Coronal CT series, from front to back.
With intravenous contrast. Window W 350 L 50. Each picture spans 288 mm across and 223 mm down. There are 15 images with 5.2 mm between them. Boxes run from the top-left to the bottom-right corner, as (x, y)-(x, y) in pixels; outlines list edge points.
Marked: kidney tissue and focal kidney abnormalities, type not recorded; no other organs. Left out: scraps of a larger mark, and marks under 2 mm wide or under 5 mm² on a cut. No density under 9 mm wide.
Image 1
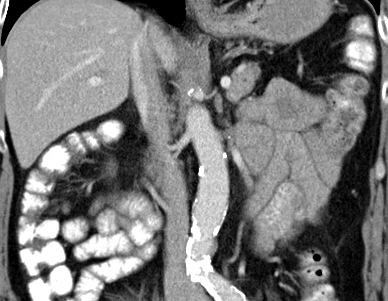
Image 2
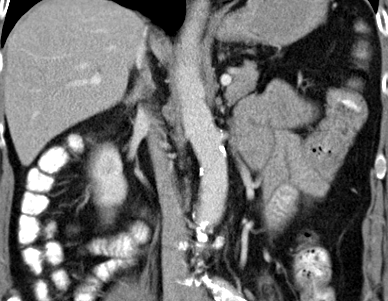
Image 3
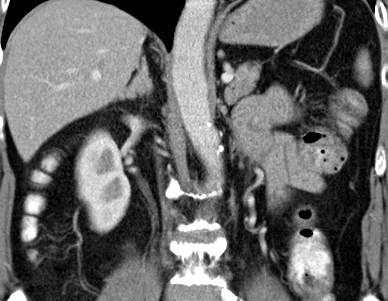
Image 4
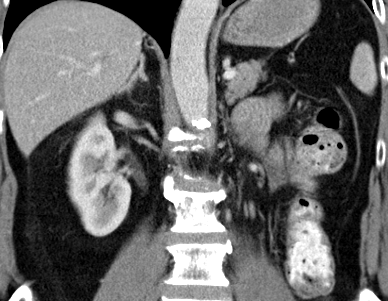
The right kidney comes into view on image 2. On image 4, right kidney (67, 114)-(133, 239). No abnormality is marked on images 1 to 4.
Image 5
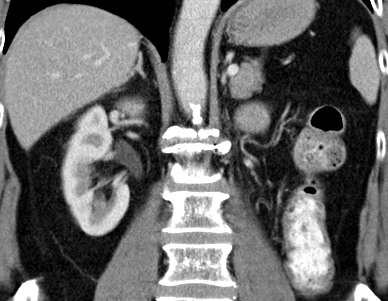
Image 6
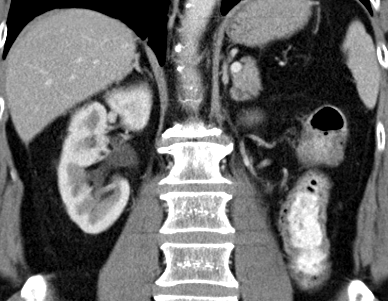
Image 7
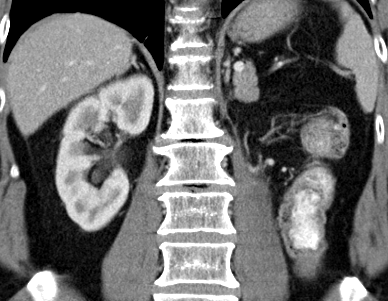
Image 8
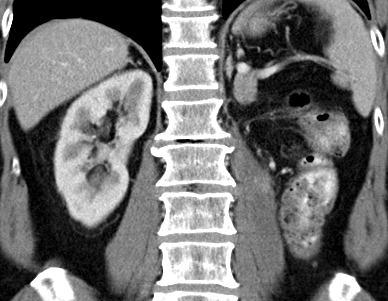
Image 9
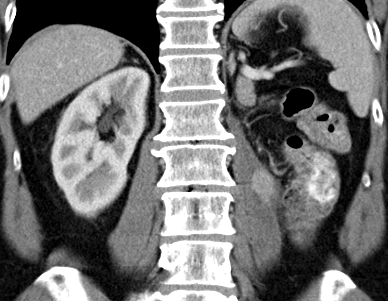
No abnormality is marked on images 5 to 9.
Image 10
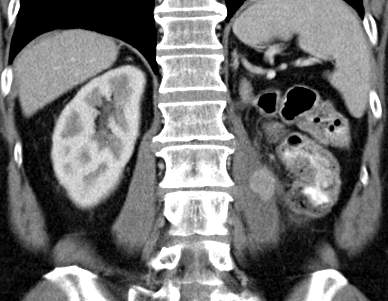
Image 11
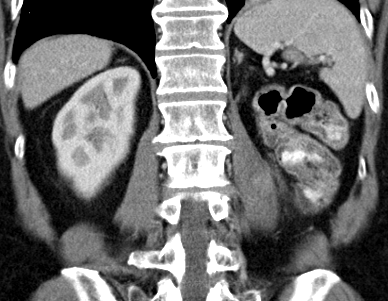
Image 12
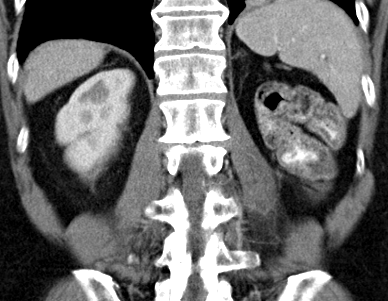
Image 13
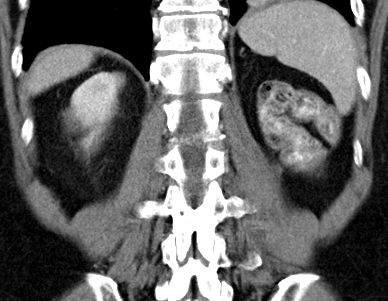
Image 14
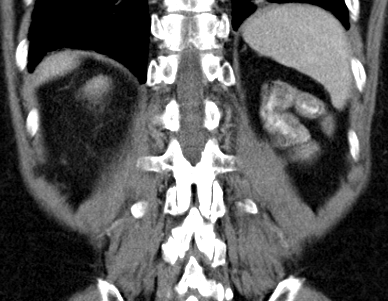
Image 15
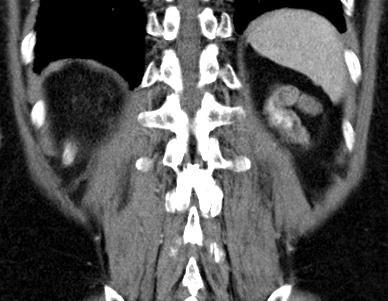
On image 14, right kidney (88, 75)-(109, 94). Images 10 to 15: no abnormality recorded. Right kidney: last seen on image 14.
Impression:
The right kidney measures about 13.5 cm from pole to pole (tissue volume about 190 mL), with no marked abnormalities.
There is no left kidney.